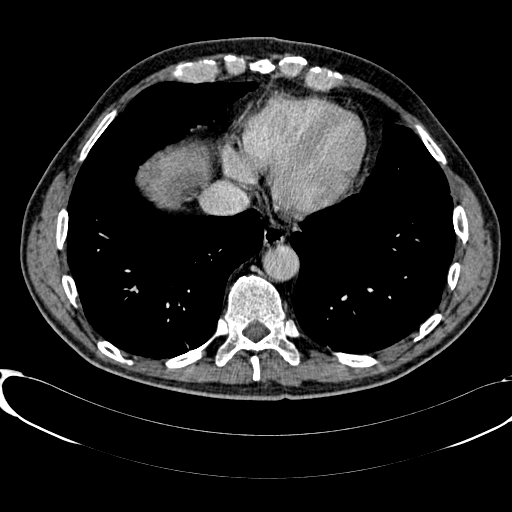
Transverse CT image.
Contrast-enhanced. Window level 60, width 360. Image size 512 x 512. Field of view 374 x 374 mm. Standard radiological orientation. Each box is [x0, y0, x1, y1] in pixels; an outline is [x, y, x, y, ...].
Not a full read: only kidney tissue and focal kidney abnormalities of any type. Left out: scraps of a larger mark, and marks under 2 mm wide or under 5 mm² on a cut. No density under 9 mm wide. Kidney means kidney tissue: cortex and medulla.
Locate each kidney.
The slice lies above the level of the kidneys, by roughly 6 cm; no kidney tissue is cut.
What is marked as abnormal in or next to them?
None.